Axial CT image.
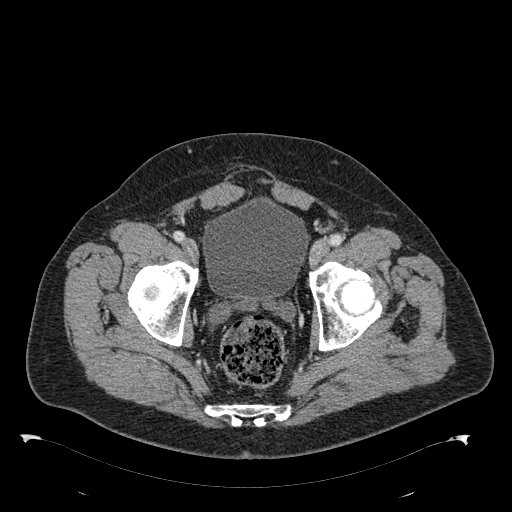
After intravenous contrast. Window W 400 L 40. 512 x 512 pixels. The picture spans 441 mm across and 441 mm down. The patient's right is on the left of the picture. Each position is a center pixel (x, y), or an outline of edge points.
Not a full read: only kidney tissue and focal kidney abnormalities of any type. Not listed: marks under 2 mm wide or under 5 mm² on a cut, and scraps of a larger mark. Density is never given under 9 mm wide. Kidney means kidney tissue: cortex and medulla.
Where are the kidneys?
No kidney is on this slice, which lies about 16 cm below the level of the kidneys.
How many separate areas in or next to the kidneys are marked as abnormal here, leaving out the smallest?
None.